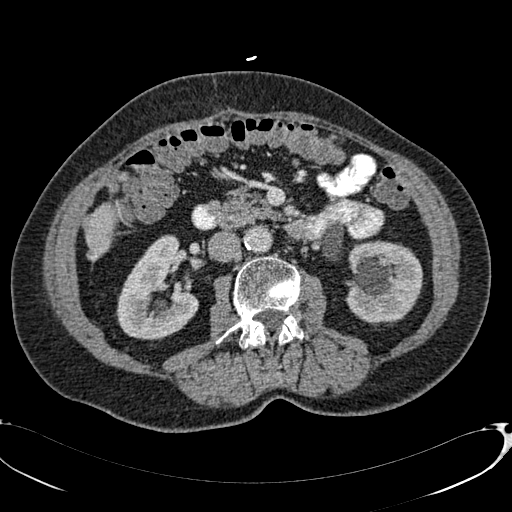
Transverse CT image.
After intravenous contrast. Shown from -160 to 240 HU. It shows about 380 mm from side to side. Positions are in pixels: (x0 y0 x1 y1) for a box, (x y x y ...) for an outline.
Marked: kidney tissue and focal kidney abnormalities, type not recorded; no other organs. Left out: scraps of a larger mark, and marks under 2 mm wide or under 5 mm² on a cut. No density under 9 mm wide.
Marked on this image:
Right kidney (116 234 200 340). Left kidney tissue: (346 240 425 325).
No focal abnormality is marked in either kidney on this image.